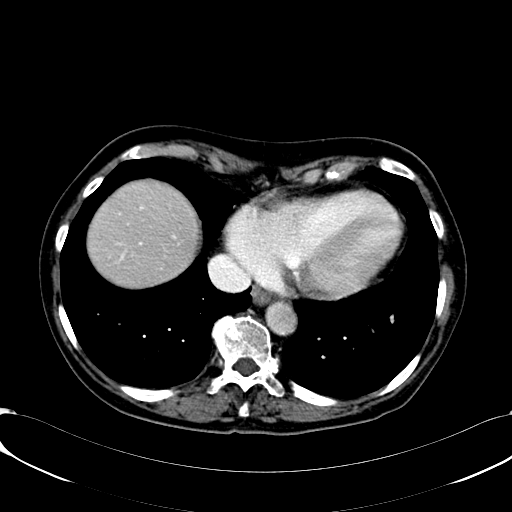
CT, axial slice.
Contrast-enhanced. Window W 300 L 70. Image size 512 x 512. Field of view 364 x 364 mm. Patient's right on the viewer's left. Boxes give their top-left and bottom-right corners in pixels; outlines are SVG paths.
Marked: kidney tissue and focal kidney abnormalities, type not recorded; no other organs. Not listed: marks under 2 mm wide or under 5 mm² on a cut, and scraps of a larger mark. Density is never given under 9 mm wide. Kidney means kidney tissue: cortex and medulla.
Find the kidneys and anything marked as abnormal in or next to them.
This slice is about 8 cm above the level of the kidneys and shows no kidney.